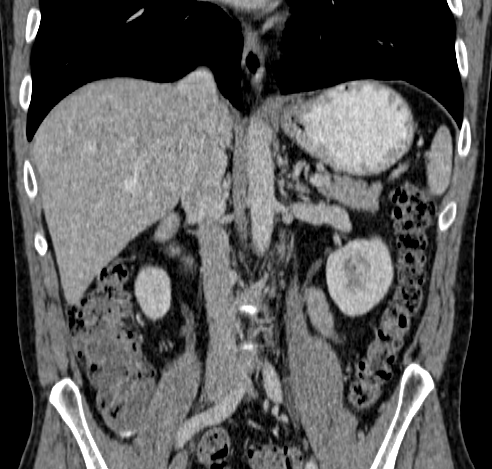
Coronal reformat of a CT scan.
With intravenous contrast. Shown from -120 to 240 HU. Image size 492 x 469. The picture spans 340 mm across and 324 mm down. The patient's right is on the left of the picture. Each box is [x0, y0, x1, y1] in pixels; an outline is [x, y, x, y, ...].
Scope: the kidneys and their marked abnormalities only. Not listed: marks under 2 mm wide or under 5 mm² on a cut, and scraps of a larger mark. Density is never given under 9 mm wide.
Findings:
Right kidney tissue: outline [144, 267, 158, 267, 165, 271, 168, 276, 170, 284, 170, 306, 166, 314, 160, 317, 150, 317, 147, 315, 135, 294, 139, 273]. Left kidney tissue: outline [375, 237, 382, 241, 387, 249, 389, 259, 393, 267, 391, 281, 384, 295, 372, 308, 361, 315, 352, 317, 340, 310, 336, 301, 329, 292, 326, 276, 327, 261, 331, 254, 347, 245, 349, 241, 352, 241, 354, 239, 371, 240].
No focal abnormality is recorded in either kidney on this cut.